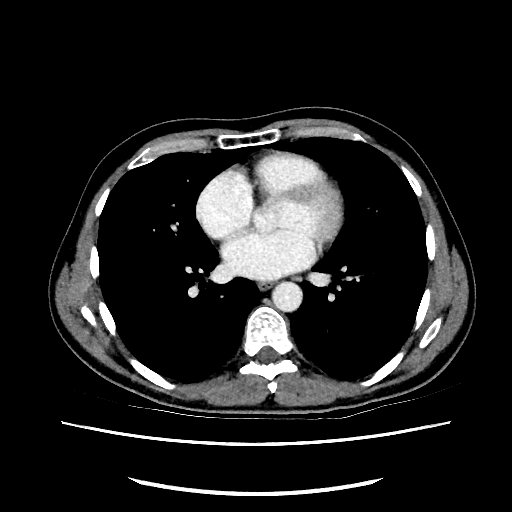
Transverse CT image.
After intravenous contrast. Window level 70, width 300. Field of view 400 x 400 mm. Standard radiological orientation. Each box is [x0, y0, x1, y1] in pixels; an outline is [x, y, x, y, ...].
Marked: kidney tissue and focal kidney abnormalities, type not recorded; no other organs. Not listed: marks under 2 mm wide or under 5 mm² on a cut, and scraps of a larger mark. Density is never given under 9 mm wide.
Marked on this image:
The slice lies above the level of the kidneys, by roughly 12 cm; no kidney tissue is cut.